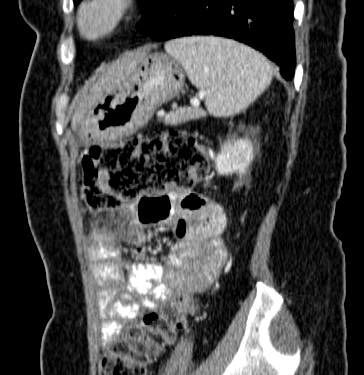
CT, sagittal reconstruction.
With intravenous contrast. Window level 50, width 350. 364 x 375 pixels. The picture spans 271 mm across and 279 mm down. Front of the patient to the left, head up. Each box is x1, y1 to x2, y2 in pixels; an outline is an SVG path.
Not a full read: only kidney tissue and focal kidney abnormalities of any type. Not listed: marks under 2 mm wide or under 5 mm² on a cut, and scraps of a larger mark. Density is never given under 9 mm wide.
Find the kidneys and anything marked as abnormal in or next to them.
Left kidney tissue: outline M245 135L251 137L255 144V161L252 164L251 169L244 181V185L240 189H233L232 179L230 177H224L217 173V171L213 167V161L216 158V153L220 148V143L222 141L227 137H243Z.
The left kidney shows no marked focal lesion here.